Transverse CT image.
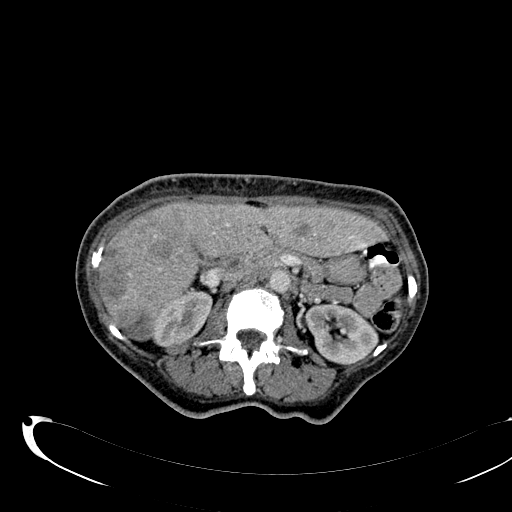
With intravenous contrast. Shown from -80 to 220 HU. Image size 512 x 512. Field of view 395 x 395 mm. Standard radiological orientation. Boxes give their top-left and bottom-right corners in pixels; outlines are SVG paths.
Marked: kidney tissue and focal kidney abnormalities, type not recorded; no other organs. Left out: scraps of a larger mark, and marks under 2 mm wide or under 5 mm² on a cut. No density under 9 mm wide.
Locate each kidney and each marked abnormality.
The right renal parenchyma is at x1=153 y1=291 x2=214 y2=348, at the level of its upper pole. Left kidney x1=305 y1=302 x2=380 y2=366.
No focal abnormality is marked in either kidney on this image.